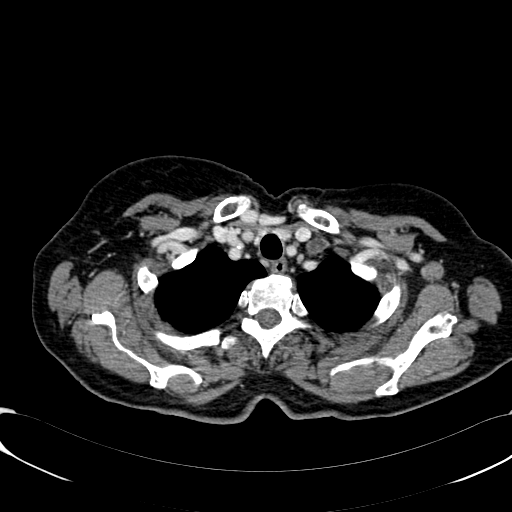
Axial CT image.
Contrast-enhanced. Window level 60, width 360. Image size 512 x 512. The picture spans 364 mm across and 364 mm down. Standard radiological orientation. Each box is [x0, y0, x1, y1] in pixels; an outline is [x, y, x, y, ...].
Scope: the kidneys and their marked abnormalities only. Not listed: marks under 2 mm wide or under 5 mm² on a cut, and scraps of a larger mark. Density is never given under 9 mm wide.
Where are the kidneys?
This slice is about 26 cm above the level of the kidneys and shows no kidney.
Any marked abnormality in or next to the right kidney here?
No.
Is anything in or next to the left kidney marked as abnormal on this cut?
No.